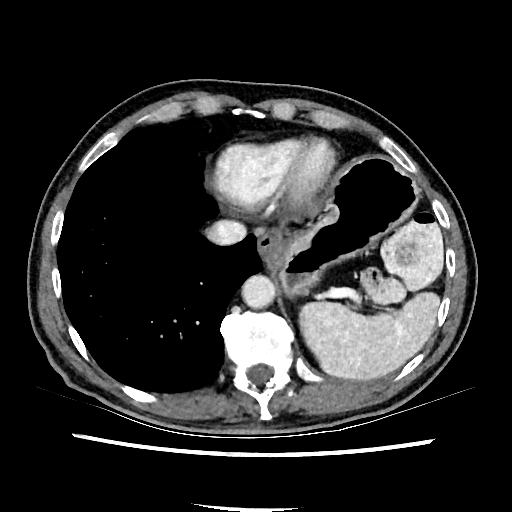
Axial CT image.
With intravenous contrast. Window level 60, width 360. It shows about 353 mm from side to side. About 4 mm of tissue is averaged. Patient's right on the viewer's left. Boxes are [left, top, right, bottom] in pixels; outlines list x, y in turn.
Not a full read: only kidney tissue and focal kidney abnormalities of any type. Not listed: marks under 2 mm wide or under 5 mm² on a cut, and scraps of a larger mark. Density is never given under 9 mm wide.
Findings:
The slice lies above the level of the kidneys, by less than 3 cm; no kidney tissue is cut.